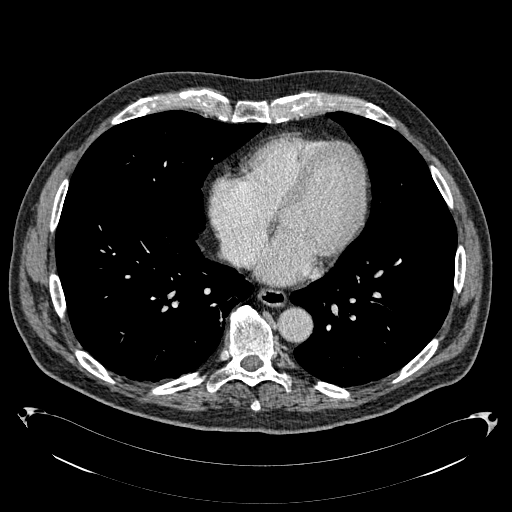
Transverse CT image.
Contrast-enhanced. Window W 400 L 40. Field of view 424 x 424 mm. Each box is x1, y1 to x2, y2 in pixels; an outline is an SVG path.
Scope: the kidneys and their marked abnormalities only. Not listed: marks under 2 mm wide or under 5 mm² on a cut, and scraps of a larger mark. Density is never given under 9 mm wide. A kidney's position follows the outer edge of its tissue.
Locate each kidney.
The slice lies above the level of the kidney, by roughly 9 cm; no kidney tissue is cut.
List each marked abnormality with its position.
None.